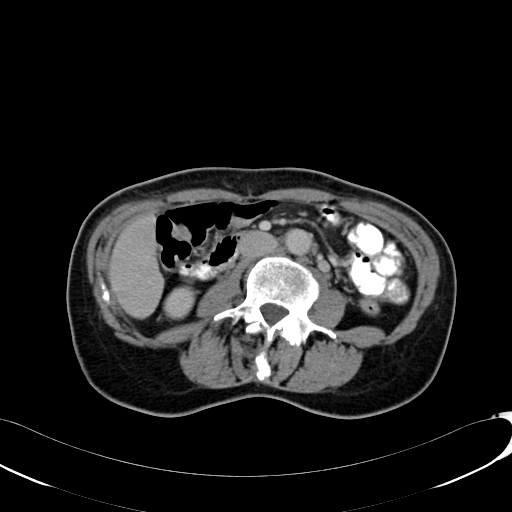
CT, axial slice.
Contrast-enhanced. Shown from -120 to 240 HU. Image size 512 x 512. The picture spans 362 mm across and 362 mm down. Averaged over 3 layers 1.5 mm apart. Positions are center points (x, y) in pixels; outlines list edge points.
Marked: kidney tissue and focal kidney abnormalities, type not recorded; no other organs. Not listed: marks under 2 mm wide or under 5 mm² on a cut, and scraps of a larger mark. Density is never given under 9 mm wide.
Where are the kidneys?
Right kidney tissue: outline (185, 286) (191, 287) (195, 291) (194, 306) (192, 307) (191, 311) (187, 317) (183, 318) (182, 320) (171, 320) (170, 318) (167, 317) (167, 315) (165, 314) (164, 311) (165, 300) (175, 289) (177, 289) (178, 287) (184, 287), cut through its lower pole. The left kidney is not seen on this cut.
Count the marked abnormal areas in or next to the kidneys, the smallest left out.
None.
The right kidney shows no marked focal lesion here.